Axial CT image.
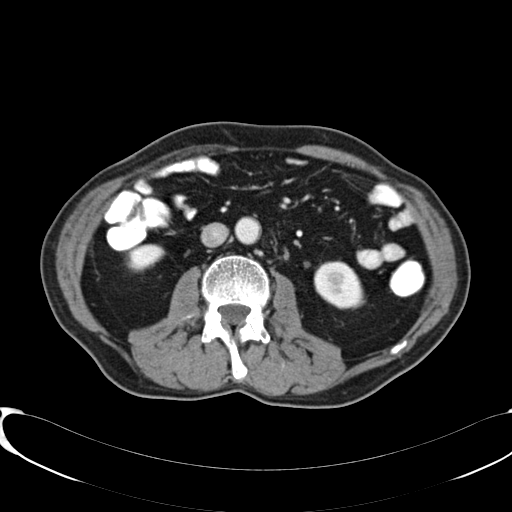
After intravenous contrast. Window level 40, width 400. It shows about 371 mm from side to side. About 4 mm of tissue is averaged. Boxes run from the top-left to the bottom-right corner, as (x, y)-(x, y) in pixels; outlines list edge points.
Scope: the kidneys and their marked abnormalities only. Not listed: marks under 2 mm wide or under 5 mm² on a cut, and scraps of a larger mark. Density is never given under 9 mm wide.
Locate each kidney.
Right kidney tissue: (128, 242)-(166, 271); the slice crosses its lower third. Left kidney tissue: (313, 259)-(365, 310), cut through its lower third.
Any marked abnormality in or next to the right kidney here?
No. No focal abnormality is marked in the right kidney on this image.
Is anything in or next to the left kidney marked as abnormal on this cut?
No. No focal abnormality is marked in the left kidney on this image.